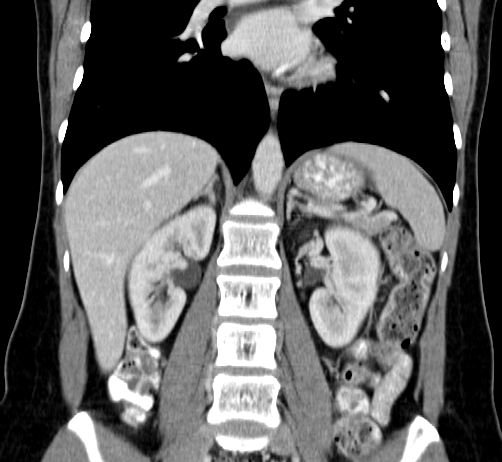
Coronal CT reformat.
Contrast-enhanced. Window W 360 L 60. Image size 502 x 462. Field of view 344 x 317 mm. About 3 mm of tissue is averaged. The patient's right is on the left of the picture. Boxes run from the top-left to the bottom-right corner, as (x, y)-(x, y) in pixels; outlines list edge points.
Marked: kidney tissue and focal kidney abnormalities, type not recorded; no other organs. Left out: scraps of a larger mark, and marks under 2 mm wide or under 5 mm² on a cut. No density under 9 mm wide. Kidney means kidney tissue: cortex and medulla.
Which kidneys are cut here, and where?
Right kidney tissue: (127, 203)-(218, 346). The left renal parenchyma is at (308, 224)-(381, 350).
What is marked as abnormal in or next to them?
No focal abnormality is marked in either kidney on this image.